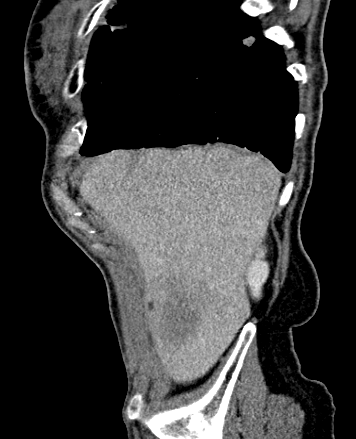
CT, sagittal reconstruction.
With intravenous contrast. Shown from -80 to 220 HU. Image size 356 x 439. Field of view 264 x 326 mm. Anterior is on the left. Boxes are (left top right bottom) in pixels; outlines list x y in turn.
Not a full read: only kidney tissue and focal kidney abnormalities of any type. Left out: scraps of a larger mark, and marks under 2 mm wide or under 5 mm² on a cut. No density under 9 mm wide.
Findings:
Right kidney tissue: (248 256 270 299).
No abnormality is recorded in the right kidney on this cut.